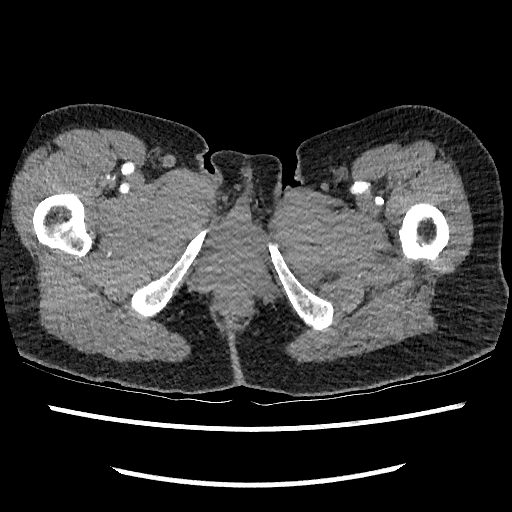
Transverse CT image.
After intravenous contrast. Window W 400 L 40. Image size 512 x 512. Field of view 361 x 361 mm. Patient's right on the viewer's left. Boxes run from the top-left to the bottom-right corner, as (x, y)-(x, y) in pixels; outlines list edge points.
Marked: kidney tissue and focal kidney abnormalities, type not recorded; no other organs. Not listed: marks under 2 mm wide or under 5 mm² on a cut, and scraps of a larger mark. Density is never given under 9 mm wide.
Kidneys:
This slice is roughly 20 cm below the level of the kidneys and shows no kidney.